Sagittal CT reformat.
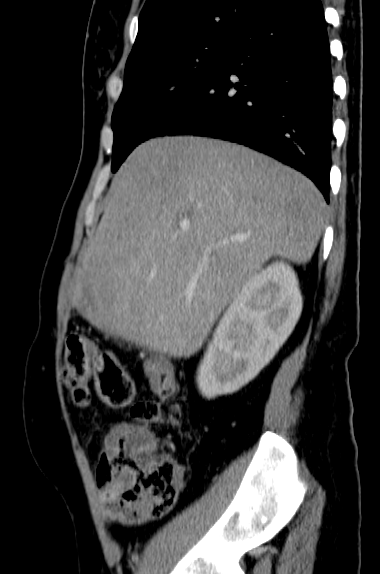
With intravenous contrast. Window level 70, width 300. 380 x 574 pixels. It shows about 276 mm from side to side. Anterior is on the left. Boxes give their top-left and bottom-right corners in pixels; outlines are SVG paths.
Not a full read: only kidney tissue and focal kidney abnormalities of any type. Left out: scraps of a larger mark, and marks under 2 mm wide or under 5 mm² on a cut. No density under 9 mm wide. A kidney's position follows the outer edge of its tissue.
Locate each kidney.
Right kidney tissue: outline M275 261L287 262L299 277L298 283L303 298L302 314L299 322L294 327V330L284 345L252 382L233 394H222L214 399L205 398L198 392L199 388L195 383L196 370L203 358L204 353L213 340L216 327L221 321L228 306L233 301V296L259 270Z.
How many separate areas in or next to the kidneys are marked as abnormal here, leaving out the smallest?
None.
No focal lesion is recorded in the right kidney on this cut.